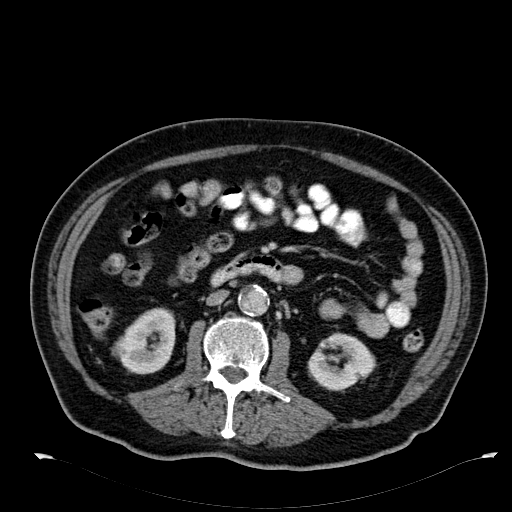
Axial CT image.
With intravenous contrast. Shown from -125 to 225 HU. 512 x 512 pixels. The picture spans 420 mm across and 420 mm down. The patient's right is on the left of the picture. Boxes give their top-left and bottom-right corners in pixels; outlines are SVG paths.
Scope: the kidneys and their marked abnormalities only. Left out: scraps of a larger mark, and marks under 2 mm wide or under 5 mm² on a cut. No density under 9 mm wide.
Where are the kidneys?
Right kidney x1=114 y1=306 x2=178 y2=375; the slice crosses its lower third. The left renal parenchyma is at x1=306 y1=331 x2=377 y2=392.
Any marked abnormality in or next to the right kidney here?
No. No lesion is recorded in the right kidney on this cut.
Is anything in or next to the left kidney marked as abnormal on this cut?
Yes. The left kidney has a lesion of 6 mm, posterolateral part, at x1=354 y1=372 x2=363 y2=379.